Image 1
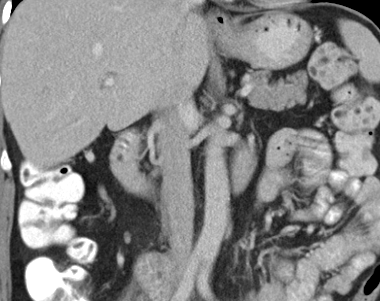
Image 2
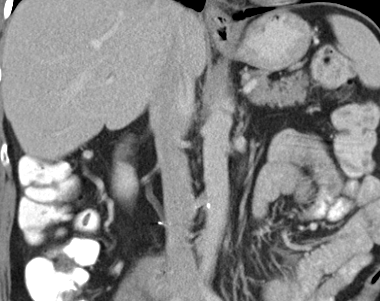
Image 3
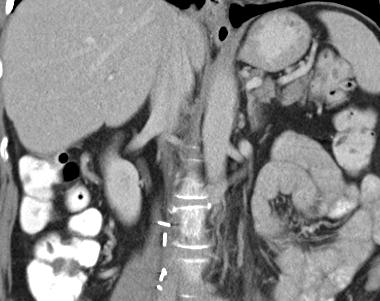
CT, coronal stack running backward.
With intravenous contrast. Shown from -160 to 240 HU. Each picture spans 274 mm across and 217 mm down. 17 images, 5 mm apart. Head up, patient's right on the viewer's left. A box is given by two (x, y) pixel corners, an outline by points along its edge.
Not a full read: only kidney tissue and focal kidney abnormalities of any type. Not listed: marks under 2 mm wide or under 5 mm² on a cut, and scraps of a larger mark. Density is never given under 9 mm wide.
Right kidney: first seen on image 2. On image 3, right kidney (102, 146)-(142, 225).
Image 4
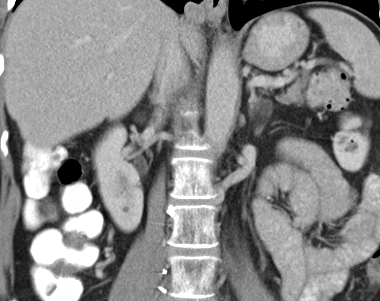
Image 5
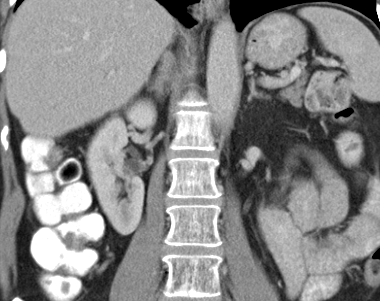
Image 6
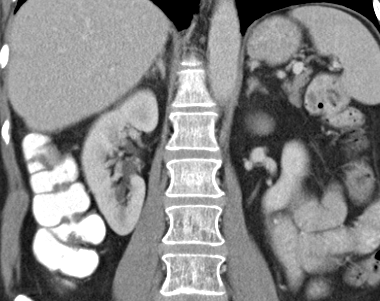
The left kidney comes into view on image 6. On image 6, right kidney (80, 88)-(160, 238). Right renal focal abnormality, on image 4 at (122, 206)-(129, 213); smaller than 5 mm in this plane.
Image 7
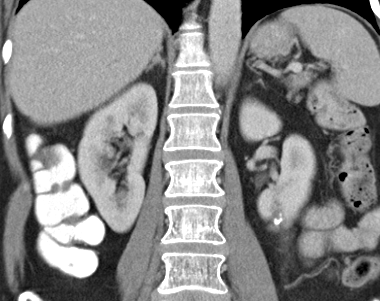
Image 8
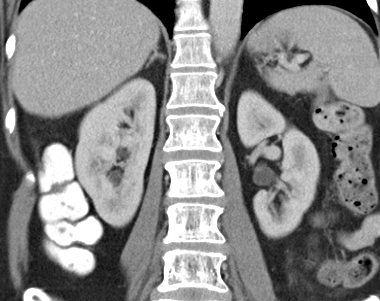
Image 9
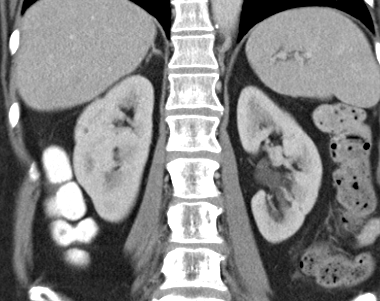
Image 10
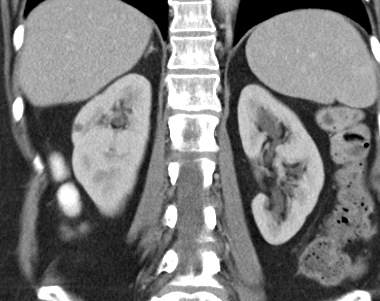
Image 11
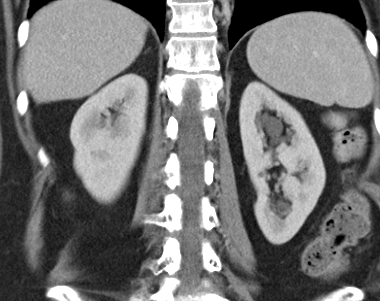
On image 8, right kidney (73, 76)-(158, 230) and left kidney (235, 89)-(322, 240). Right renal focal abnormality, anterior part, at the junction of the middle third and upper third, on image 7 at (105, 117)-(114, 122). The left kidney has a focal abnormality of 8 by 7 mm, anterior lower third, on images 7 to 8, widest on image 7 at (271, 210)-(281, 221). 7 by 5 mm focal abnormality of the right kidney, lateral part, at the junction of the middle third and upper third, on images 9 to 10, widest on image 10 at (72, 123)-(84, 132). 6 by 4 mm focal abnormality of the left kidney, medial middle third, on image 11 at (257, 170)-(264, 180).
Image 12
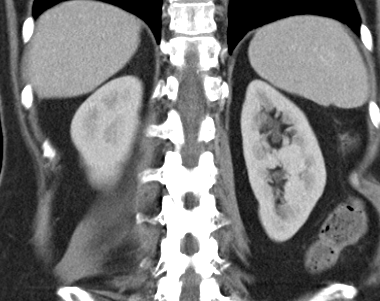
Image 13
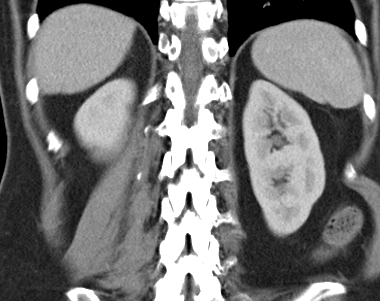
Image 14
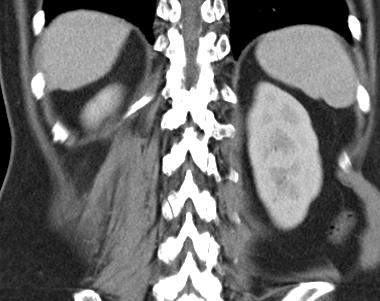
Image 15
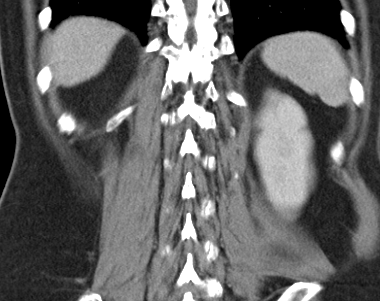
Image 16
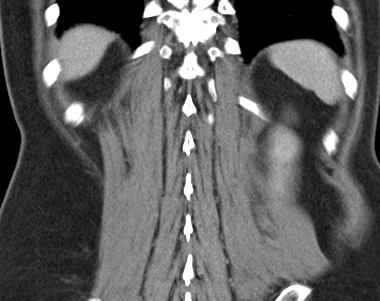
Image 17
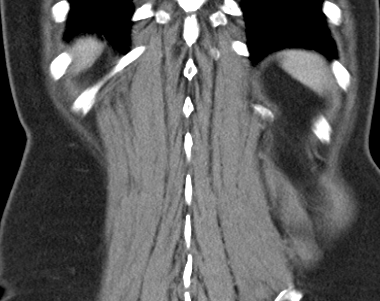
On image 14, right kidney (81, 83)-(122, 132) and left kidney (246, 80)-(325, 231). Right kidney: last seen on image 14. The left kidney ends on image 16.
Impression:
The right kidney measures about 12 cm from pole to pole (tissue volume about 160 mL), with three marked focal abnormalities seen on these images.
The left kidney measures about 12 cm from pole to pole (tissue volume about 160 mL), with two marked focal abnormalities seen on these images.